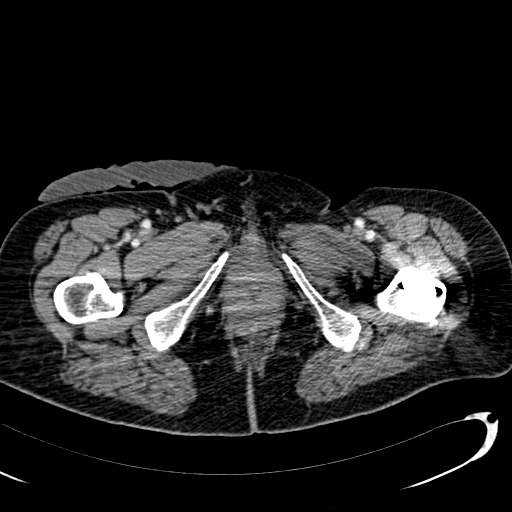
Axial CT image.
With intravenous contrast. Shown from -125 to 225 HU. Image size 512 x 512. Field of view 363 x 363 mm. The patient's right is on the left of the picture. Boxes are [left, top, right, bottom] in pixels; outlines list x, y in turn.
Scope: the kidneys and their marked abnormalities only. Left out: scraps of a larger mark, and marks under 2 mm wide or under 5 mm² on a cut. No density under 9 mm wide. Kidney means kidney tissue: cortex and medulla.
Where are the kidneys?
This slice is about 18 cm below the level of the kidneys and shows no kidney.
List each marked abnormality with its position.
None.